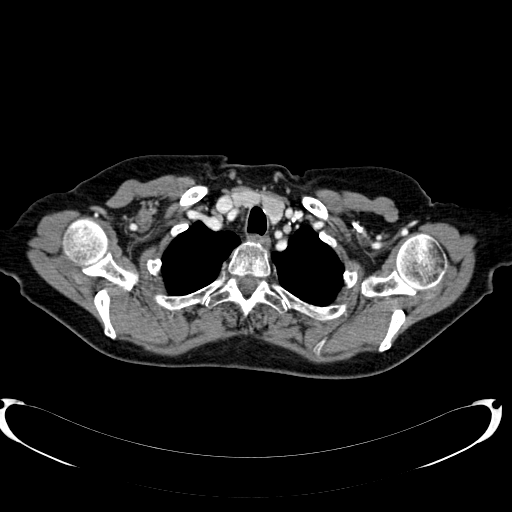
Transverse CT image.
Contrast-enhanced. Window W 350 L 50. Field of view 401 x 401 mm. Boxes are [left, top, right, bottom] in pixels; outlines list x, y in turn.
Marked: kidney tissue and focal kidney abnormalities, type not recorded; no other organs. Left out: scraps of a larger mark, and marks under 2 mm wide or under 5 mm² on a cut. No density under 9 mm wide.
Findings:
This slice is roughly 21 cm above the level of the kidneys and shows no kidney.